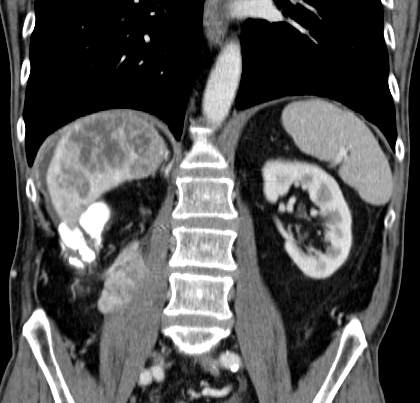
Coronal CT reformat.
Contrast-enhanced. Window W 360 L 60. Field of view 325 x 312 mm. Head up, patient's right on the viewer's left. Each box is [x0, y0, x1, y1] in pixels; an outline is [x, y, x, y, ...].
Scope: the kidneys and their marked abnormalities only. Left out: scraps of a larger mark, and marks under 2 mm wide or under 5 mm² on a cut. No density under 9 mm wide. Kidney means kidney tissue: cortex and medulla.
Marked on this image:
There is no right kidney. Left kidney tissue: [261, 158, 354, 281].
No lesion is recorded in the left kidney on this cut.